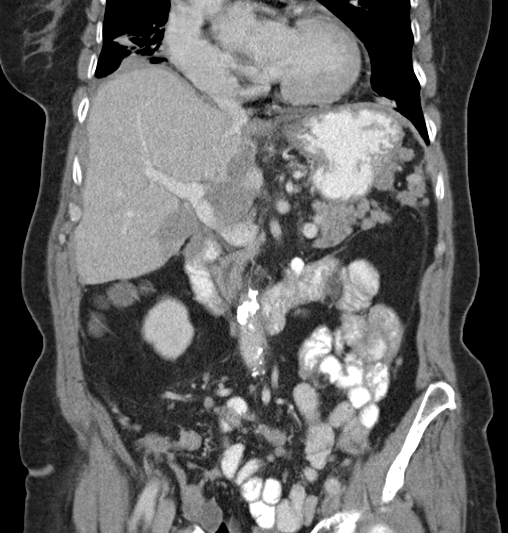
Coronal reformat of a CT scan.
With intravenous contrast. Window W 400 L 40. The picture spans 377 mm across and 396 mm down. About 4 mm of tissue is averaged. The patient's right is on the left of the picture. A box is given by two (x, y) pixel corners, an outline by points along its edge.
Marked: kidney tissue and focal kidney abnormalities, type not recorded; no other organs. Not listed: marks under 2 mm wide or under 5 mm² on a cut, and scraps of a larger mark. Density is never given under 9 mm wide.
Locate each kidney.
The right renal parenchyma is at (142, 297)-(195, 360). The left kidney is not seen on this cut.
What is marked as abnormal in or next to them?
No focal abnormality is marked in the right kidney on this image.